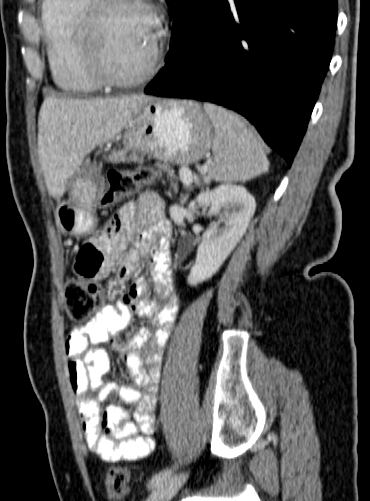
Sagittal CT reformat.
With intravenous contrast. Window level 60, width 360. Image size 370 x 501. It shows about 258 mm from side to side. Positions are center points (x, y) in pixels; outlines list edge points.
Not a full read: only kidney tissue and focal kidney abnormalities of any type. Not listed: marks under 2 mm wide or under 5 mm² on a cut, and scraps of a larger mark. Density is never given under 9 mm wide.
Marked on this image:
Left kidney tissue: outline (223, 185) (240, 185) (242, 187) (245, 187) (256, 201) (256, 210) (254, 212) (253, 219) (250, 221) (248, 225) (246, 232) (238, 242) (230, 256) (223, 264) (223, 266) (220, 268) (220, 270) (209, 280) (206, 280) (198, 286) (191, 286) (187, 281) (194, 260) (197, 257) (198, 246) (203, 239) (205, 233) (212, 226) (216, 228) (220, 224) (220, 217) (218, 215) (211, 215) (208, 211) (198, 209) (195, 206) (195, 199) (202, 192) (213, 191) (216, 187) (221, 187).
No focal lesion is recorded in the left kidney on this cut.